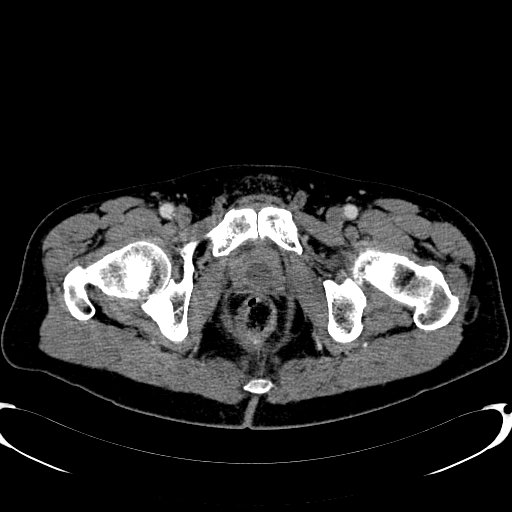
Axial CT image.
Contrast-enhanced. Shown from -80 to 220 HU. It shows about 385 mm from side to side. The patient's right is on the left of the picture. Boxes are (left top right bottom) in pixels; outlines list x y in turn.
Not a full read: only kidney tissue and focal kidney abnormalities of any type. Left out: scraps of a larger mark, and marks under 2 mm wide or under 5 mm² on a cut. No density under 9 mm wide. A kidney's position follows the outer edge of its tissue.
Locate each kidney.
The slice lies below the level of the kidneys, by roughly 18 cm; no kidney tissue is cut.
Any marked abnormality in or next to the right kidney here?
No.
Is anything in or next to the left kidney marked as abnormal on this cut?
No.